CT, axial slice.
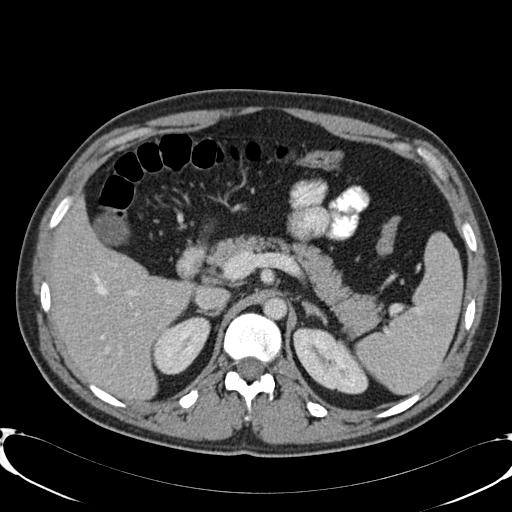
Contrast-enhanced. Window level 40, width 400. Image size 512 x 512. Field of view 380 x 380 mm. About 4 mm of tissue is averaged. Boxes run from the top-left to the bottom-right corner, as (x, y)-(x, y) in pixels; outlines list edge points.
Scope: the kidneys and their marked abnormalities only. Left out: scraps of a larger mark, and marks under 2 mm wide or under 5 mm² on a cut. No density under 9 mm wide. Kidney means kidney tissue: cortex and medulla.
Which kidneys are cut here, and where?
The right renal parenchyma is at (153, 316)-(212, 376), at the level of its upper third. Left kidney tissue: (292, 328)-(368, 396); the slice crosses its upper third.
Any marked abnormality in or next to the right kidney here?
No. No focal abnormality is marked in the right kidney on this image.
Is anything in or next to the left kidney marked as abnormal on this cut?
No. The left kidney shows no marked focal lesion here.